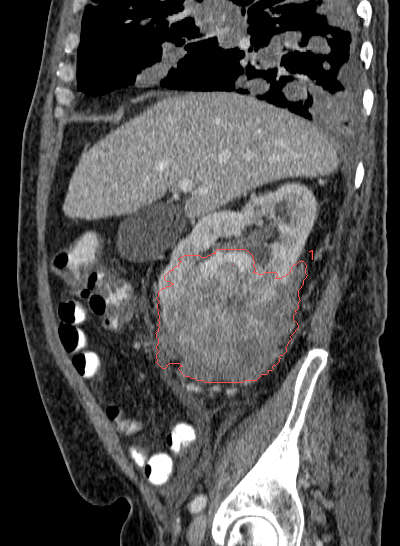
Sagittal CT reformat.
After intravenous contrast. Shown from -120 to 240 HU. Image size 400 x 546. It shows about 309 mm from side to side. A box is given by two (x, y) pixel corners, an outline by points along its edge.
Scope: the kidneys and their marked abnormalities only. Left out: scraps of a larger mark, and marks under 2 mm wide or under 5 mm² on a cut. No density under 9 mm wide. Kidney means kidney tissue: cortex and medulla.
Right kidney tissue: outline (287, 183) (301, 183) (311, 191) (311, 193) (314, 195) (318, 203) (318, 212) (314, 225) (304, 244) (302, 255) (303, 262) (298, 263) (297, 266) (293, 268) (291, 274) (283, 280) (273, 280) (276, 276) (274, 274) (266, 274) (264, 276) (252, 274) (254, 270) (252, 268) (253, 260) (267, 261) (271, 257) (281, 235) (277, 227) (277, 222) (286, 222) (288, 220) (288, 211) (281, 204) (276, 209) (274, 214) (266, 216) (260, 222) (256, 222) (242, 229) (229, 229) (224, 231) (216, 240) (214, 247) (207, 247) (203, 249) (196, 257) (185, 257) (184, 259) (182, 259) (181, 259) (184, 261) (181, 264) (180, 267) (176, 269) (175, 272) (170, 273) (166, 278) (167, 280) (174, 282) (176, 286) (164, 290) (160, 295) (157, 294) (159, 276) (167, 267) (171, 259) (170, 257) (173, 254) (177, 245) (191, 232) (198, 220) (200, 220) (205, 214) (211, 214) (217, 210) (233, 210) (235, 212) (238, 212) (244, 207) (246, 202) (251, 200) (254, 196) (258, 194) (264, 194) (268, 191) (274, 191).
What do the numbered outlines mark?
1. Focal abnormality of the right kidney, 136 mm, about 60 HU inside, lower than the kidney tissue beside it (about 90 HU).
Marked but not outlined on the picture:
Focal abnormality of the right kidney, at (251, 205)-(262, 213); seen only at its margin on this cut.